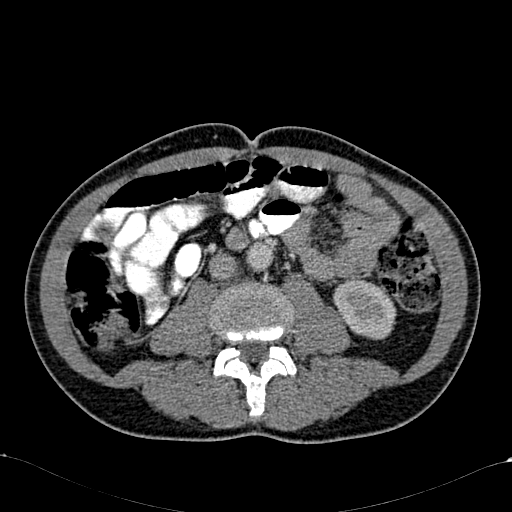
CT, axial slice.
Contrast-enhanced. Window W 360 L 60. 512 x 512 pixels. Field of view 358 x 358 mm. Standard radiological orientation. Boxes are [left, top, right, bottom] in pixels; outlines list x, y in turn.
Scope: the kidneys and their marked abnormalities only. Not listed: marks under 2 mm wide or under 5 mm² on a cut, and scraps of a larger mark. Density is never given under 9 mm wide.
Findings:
The right kidney is not seen on this cut. The left renal parenchyma is at [331, 278, 398, 341]; the slice crosses its lower third.
The left kidney shows no marked focal lesion here.